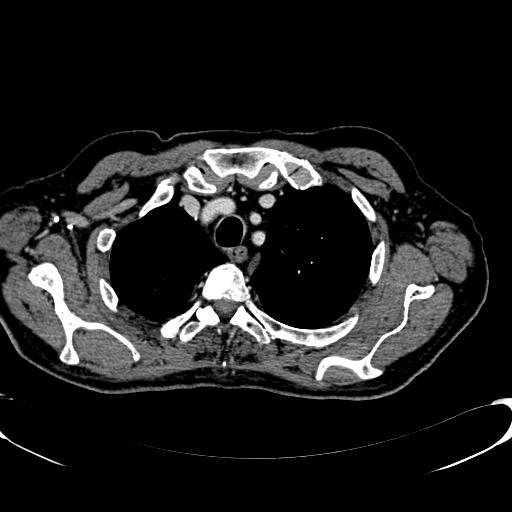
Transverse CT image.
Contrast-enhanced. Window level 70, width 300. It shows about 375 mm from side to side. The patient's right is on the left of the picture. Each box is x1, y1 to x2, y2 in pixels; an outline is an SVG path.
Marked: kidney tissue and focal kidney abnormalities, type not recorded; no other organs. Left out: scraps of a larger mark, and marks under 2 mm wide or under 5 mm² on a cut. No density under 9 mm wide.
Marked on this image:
The slice lies above the level of the kidneys, by about 23 cm; no kidney tissue is cut.